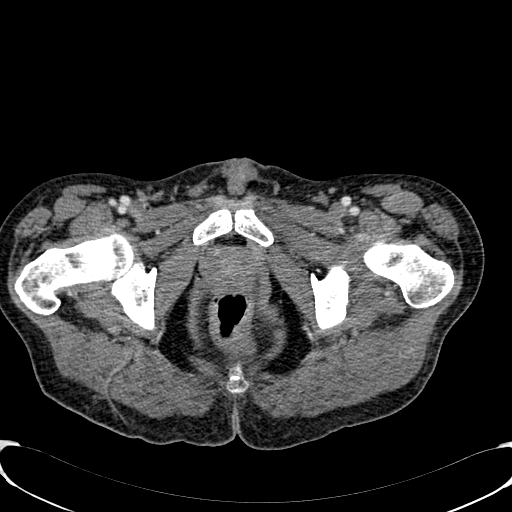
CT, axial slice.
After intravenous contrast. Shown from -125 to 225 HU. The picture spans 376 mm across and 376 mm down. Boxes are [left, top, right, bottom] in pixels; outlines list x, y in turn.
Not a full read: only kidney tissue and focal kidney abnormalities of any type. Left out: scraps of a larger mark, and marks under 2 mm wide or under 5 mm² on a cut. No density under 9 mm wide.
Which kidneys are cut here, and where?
No kidney is on this slice, which lies roughly 18 cm below the level of the kidneys.
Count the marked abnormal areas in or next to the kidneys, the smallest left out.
None.